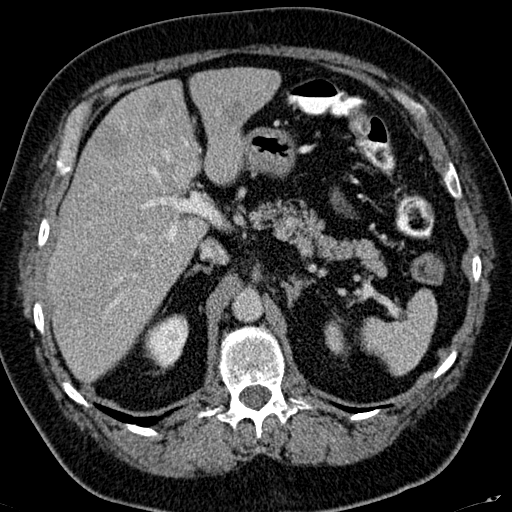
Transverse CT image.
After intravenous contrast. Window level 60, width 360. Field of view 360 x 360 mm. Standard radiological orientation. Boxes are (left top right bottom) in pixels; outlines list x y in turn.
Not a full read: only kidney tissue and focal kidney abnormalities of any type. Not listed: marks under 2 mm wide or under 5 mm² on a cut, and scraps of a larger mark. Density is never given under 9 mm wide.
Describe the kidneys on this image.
Right kidney tissue: (143 314 190 369); the slice crosses its upper pole. Left kidney (322 319 348 356), at the level of its upper pole.
No lesion is recorded in either kidney on this cut.